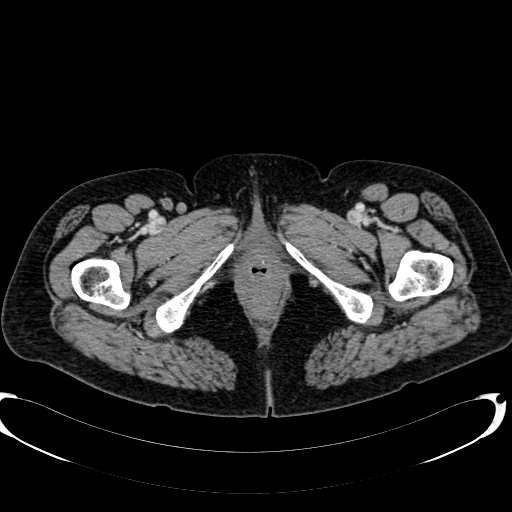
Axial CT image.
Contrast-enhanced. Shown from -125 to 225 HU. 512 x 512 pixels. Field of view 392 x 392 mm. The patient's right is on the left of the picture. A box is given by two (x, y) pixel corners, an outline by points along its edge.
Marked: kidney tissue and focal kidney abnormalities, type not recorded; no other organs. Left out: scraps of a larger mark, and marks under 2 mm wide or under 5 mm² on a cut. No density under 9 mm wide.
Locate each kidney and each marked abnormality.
This slice is roughly 21 cm below the level of the kidneys and shows no kidney.